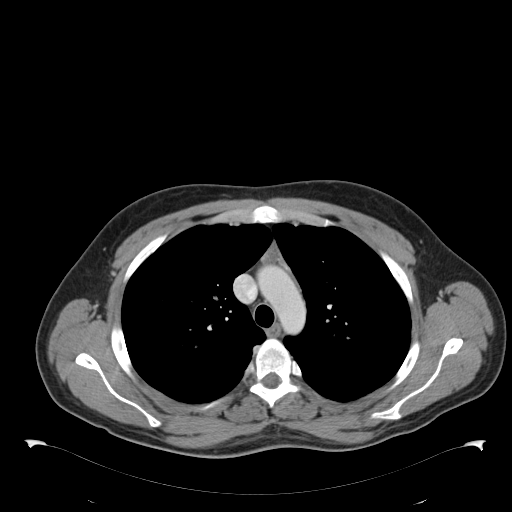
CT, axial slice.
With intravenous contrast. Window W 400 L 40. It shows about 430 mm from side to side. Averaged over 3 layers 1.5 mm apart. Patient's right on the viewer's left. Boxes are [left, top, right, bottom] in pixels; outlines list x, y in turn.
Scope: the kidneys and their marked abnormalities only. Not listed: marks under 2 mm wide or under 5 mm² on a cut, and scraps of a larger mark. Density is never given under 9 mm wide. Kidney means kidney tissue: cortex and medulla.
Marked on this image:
No kidney is on this slice, which lies about 20 cm above the level of the kidneys.